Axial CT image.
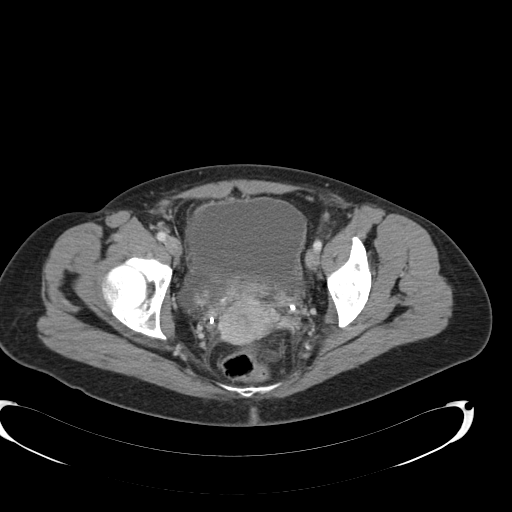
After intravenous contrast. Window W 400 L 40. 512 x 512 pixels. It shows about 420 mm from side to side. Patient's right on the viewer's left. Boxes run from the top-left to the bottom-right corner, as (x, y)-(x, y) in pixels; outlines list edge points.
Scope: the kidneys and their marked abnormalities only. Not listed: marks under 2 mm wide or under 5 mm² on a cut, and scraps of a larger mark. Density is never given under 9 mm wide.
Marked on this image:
The slice lies below the level of the kidneys, by about 16 cm; no kidney tissue is cut.